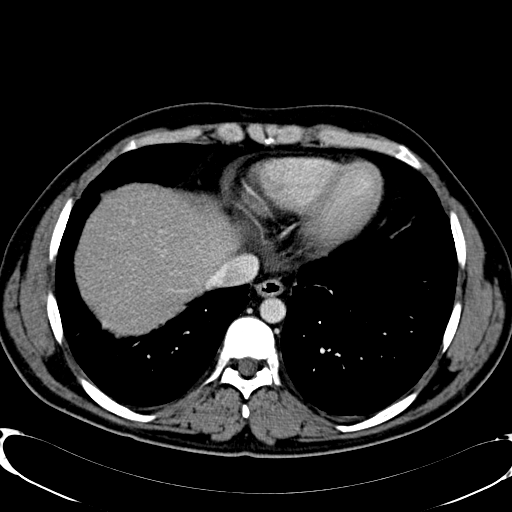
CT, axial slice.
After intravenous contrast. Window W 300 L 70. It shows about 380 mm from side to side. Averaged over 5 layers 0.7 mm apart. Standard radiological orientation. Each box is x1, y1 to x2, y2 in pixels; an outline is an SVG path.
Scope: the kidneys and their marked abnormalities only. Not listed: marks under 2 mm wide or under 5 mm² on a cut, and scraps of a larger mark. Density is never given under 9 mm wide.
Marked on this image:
The slice lies above the level of the kidneys, by about 6 cm; no kidney tissue is cut.